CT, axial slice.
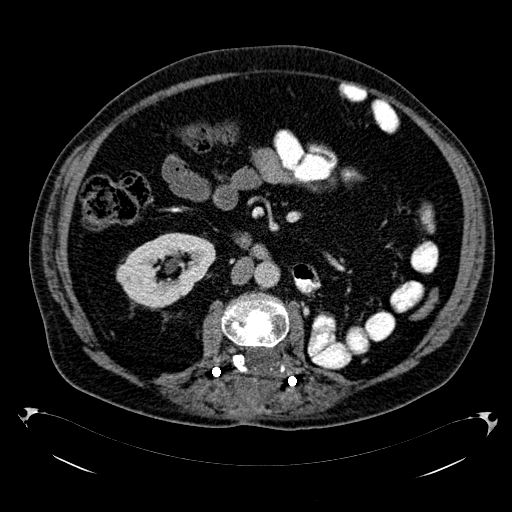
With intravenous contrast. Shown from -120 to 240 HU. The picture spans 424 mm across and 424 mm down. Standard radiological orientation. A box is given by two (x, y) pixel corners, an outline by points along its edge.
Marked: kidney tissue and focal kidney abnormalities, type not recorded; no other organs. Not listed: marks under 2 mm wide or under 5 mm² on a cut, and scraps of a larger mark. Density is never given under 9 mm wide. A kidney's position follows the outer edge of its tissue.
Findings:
Right kidney tissue: outline (170, 233) (185, 233) (187, 235) (197, 236) (200, 239) (207, 241) (214, 247) (215, 259) (206, 271) (198, 278) (198, 281) (194, 281) (192, 289) (190, 290) (189, 287) (177, 302) (163, 307) (148, 308) (134, 300) (125, 292) (122, 285) (120, 285) (120, 282) (120, 281) (118, 283) (117, 280) (118, 269) (120, 271) (121, 270) (121, 267) (126, 261) (127, 257) (130, 256) (137, 248). There is no left kidney.